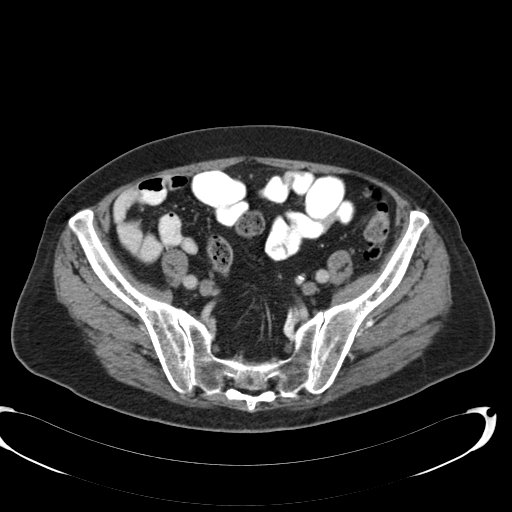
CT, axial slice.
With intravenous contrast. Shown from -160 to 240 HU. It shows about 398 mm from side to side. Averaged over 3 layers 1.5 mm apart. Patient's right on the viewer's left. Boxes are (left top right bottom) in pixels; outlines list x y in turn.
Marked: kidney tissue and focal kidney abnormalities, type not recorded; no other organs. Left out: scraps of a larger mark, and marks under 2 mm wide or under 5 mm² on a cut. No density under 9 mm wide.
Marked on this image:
This slice is roughly 11 cm below the level of the kidneys and shows no kidney.